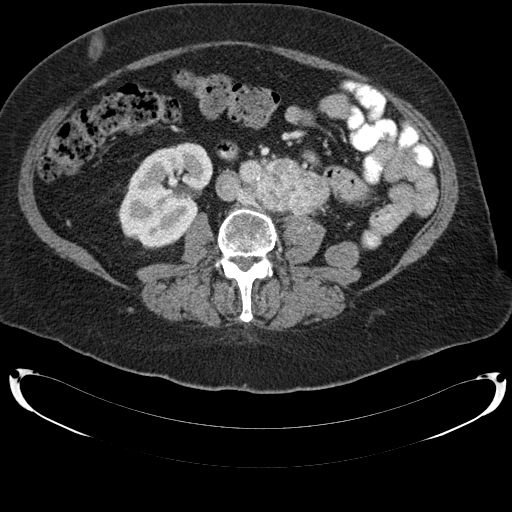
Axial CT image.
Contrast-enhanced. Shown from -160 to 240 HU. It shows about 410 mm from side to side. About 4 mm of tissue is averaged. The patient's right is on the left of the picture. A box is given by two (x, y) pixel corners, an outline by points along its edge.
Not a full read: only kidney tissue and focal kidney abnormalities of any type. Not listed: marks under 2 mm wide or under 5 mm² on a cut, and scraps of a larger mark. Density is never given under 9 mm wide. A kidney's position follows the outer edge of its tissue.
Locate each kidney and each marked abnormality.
Right kidney (118, 142)-(213, 247). The left renal fossa holds no kidney.
The right kidney shows no marked focal abnormality here.